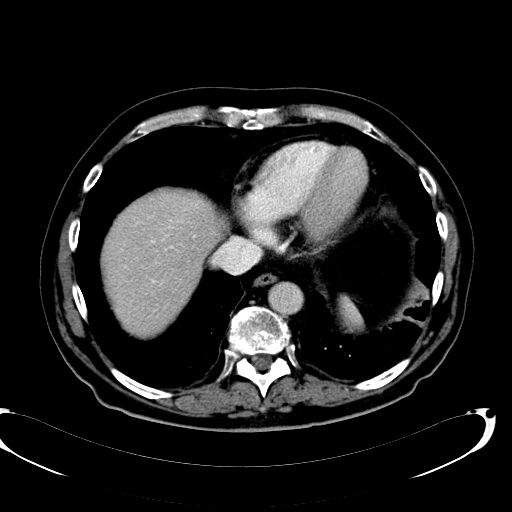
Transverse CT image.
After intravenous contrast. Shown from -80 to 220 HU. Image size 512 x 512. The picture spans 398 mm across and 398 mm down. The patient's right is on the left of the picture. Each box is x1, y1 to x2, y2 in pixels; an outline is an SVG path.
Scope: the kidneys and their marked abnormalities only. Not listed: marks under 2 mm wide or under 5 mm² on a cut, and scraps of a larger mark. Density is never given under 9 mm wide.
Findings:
This slice is about 7 cm above the level of the kidneys and shows no kidney.